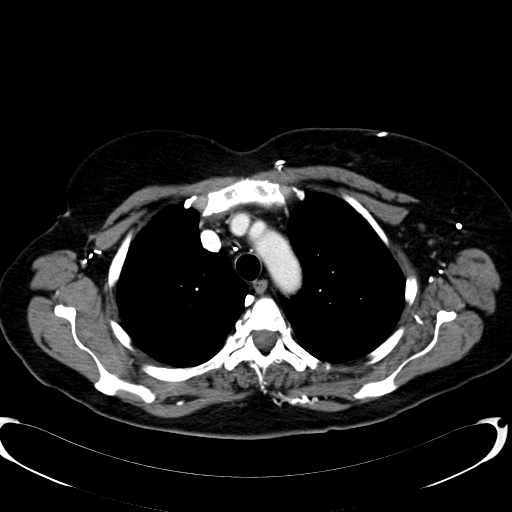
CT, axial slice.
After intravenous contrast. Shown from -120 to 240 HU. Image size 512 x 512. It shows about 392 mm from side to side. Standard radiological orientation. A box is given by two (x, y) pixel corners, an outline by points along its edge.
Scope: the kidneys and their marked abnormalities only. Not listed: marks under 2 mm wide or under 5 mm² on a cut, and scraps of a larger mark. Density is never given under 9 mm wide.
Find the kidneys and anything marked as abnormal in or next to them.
The slice lies above the level of the kidneys, by roughly 23 cm; no kidney tissue is cut.